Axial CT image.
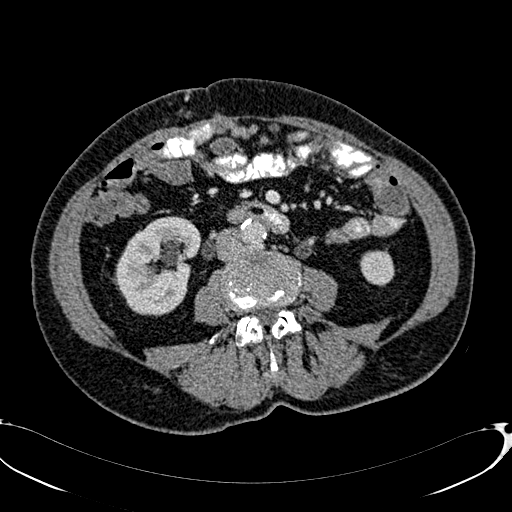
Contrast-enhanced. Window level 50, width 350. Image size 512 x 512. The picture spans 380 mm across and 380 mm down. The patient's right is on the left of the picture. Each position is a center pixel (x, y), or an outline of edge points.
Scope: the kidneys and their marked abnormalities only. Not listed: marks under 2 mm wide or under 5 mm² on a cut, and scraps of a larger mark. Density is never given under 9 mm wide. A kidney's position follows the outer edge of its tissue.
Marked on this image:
Right kidney tissue: outline (164, 217) (185, 218) (192, 221) (199, 230) (201, 235) (201, 243) (197, 253) (194, 256) (188, 256) (182, 244) (173, 238) (170, 238) (160, 246) (159, 253) (149, 264) (151, 271) (153, 273) (159, 277) (165, 271) (177, 270) (182, 263) (186, 263) (188, 265) (191, 273) (186, 282) (187, 288) (183, 293) (184, 299) (178, 306) (165, 314) (146, 315) (133, 310) (124, 300) (121, 295) (120, 287) (117, 284) (116, 271) (117, 266) (120, 262) (120, 258) (124, 253) (125, 247) (132, 238) (135, 237) (138, 233) (140, 233) (152, 222). Left kidney tissue: outline (370, 253) (384, 253) (389, 256) (393, 261) (395, 268) (394, 277) (385, 285) (374, 285) (368, 282) (362, 272) (363, 258) (367, 254), cut through its lower pole.
No focal abnormality is marked in either kidney on this image.